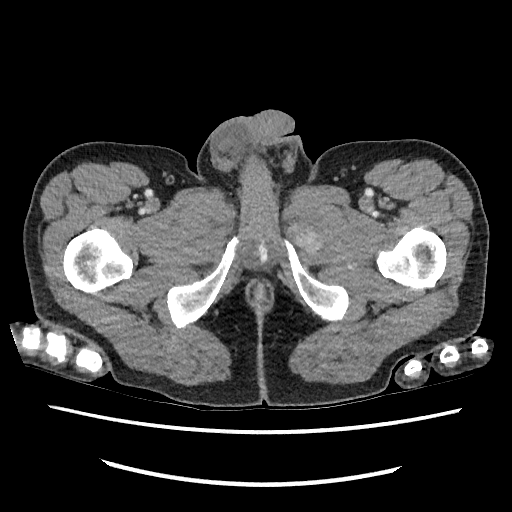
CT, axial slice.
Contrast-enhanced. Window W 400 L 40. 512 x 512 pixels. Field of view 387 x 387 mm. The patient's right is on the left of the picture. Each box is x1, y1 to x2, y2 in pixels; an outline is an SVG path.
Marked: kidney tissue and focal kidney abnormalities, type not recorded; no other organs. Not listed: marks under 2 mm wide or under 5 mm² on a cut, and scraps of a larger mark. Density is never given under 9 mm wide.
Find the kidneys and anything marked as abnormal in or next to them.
The slice lies below the level of the kidney, by roughly 24 cm; no kidney tissue is cut.